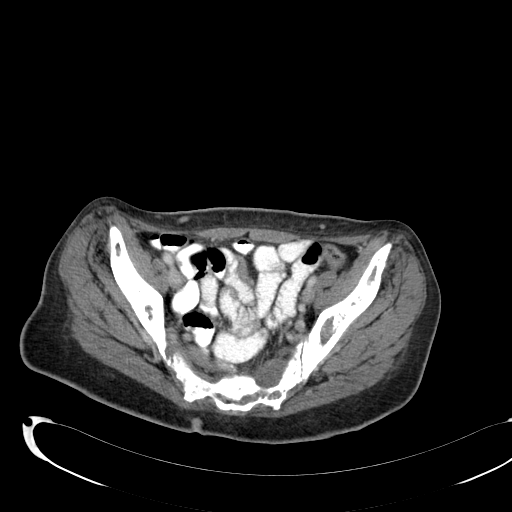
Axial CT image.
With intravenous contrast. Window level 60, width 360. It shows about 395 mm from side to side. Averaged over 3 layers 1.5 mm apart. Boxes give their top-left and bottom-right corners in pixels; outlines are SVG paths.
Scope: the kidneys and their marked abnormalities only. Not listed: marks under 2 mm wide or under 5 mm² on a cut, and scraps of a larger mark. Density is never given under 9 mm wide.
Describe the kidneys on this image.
No kidney is on this slice, which lies about 8 cm below the level of the kidneys.